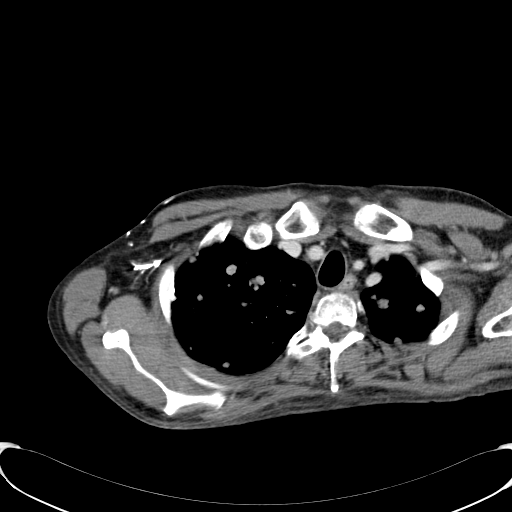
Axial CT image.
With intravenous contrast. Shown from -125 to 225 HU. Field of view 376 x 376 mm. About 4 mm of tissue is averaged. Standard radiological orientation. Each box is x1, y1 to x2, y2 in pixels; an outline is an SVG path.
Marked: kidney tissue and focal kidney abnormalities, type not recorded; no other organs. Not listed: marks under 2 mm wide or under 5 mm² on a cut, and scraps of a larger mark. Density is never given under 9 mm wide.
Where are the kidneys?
This slice is about 23 cm above the level of the kidneys and shows no kidney.
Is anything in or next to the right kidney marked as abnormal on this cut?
No.
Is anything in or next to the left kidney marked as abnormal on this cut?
No.